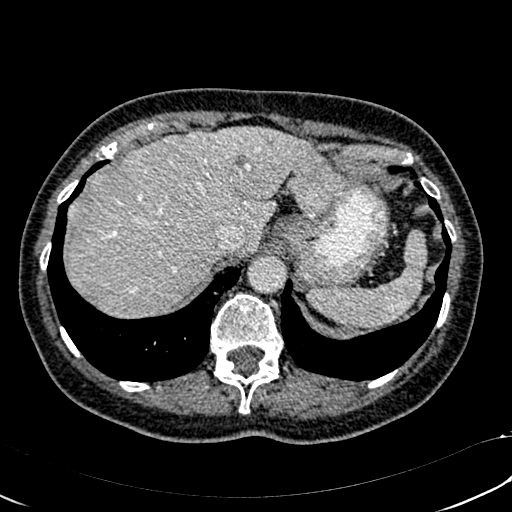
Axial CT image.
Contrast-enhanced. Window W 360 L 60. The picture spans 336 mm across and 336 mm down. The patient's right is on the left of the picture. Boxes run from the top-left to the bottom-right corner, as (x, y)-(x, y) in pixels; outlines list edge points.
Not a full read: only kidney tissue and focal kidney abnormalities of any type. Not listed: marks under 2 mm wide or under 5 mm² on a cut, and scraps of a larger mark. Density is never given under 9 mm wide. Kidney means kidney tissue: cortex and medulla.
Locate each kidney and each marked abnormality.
This slice is less than 3 cm above the level of the kidneys and shows no kidney.